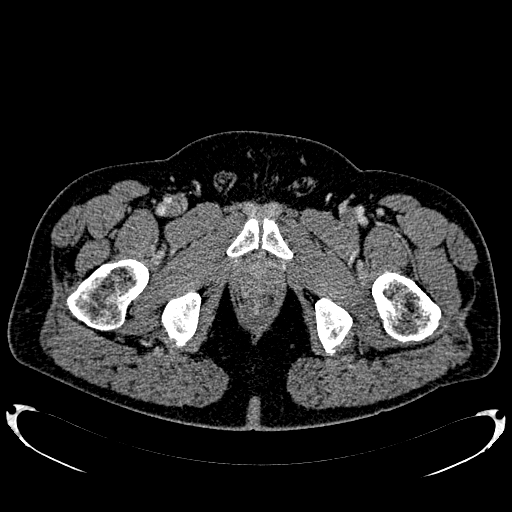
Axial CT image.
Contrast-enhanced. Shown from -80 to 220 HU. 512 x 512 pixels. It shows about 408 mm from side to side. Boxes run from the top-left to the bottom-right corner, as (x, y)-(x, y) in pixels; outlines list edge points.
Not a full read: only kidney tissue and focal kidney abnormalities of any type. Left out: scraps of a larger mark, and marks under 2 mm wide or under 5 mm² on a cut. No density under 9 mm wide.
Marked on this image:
No kidney is on this slice, which lies roughly 18 cm below the level of the kidneys.